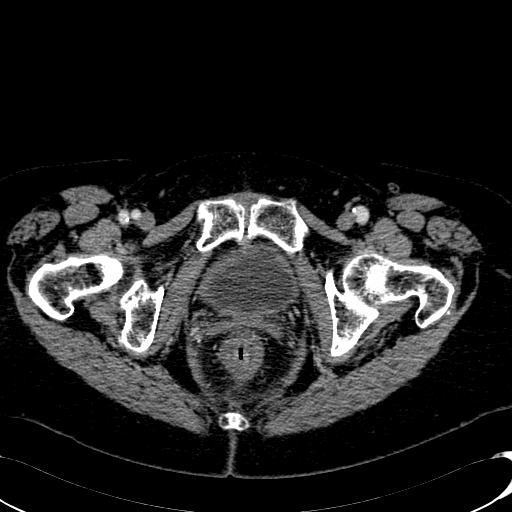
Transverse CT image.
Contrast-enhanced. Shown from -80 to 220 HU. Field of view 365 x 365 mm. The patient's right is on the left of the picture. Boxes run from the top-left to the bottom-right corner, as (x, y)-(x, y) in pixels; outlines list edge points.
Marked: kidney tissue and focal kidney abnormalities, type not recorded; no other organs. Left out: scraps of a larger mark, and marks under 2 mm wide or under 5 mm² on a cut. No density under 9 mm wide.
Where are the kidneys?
The slice lies below the level of the kidneys, by roughly 15 cm; no kidney tissue is cut.
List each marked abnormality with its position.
None.